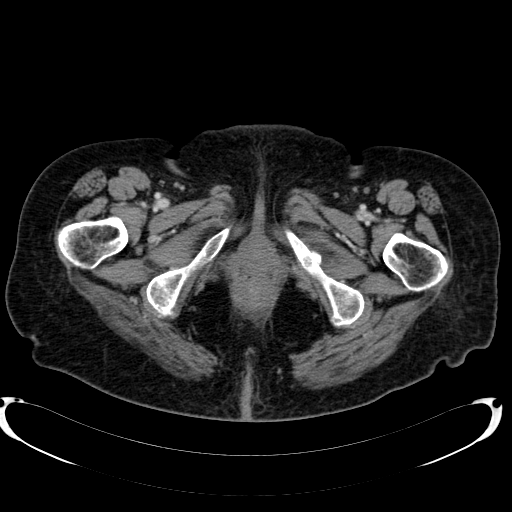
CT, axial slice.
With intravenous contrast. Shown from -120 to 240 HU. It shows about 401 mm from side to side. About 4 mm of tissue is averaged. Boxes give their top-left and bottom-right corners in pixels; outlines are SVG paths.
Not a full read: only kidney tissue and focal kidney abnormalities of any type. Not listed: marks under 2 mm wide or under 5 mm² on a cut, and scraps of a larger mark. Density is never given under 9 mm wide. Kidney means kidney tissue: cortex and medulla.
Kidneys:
This slice is roughly 18 cm below the level of the kidneys and shows no kidney.